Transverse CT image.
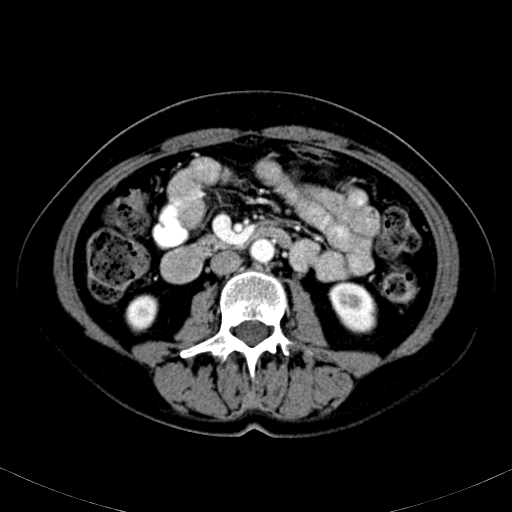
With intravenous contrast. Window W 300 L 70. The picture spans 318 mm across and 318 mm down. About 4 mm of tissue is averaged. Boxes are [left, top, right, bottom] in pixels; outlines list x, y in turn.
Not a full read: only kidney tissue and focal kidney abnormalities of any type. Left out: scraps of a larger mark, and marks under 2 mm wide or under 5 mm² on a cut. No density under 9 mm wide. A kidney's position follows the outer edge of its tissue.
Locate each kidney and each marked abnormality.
Right kidney tissue: [124, 294, 159, 332], cut through its lower pole. Left kidney tissue: [329, 281, 377, 334]; the slice crosses its lower pole.
No focal abnormality is marked in either kidney on this image.